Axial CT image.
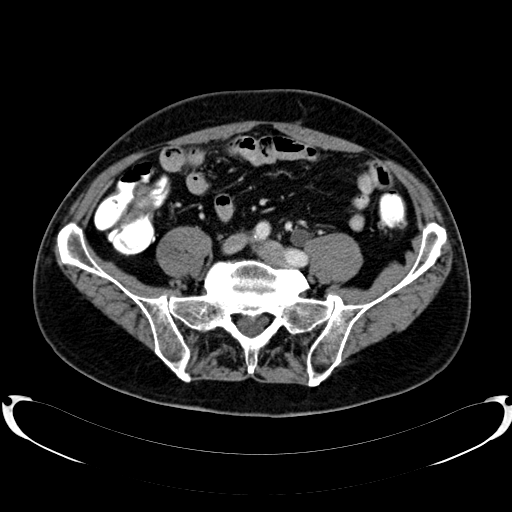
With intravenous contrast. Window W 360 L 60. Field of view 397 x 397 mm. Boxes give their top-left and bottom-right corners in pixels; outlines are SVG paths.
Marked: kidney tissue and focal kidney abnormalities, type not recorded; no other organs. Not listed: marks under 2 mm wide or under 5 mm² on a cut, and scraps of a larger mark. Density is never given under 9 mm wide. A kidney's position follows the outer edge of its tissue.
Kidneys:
The slice lies below the level of the kidneys, by about 5 cm; no kidney tissue is cut.